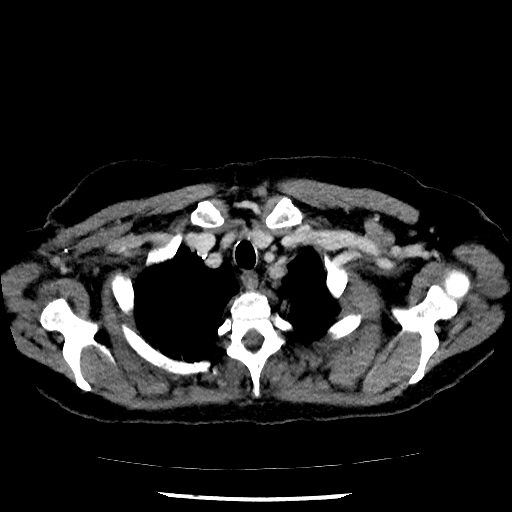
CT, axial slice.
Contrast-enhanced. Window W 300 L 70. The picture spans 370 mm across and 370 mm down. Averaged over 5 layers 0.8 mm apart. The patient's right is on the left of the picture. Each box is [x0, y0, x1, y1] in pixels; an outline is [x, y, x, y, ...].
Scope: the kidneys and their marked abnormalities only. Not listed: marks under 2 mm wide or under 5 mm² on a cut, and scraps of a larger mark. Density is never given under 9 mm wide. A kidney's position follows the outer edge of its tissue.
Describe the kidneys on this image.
No kidney is on this slice, which lies about 25 cm above the level of the kidneys.